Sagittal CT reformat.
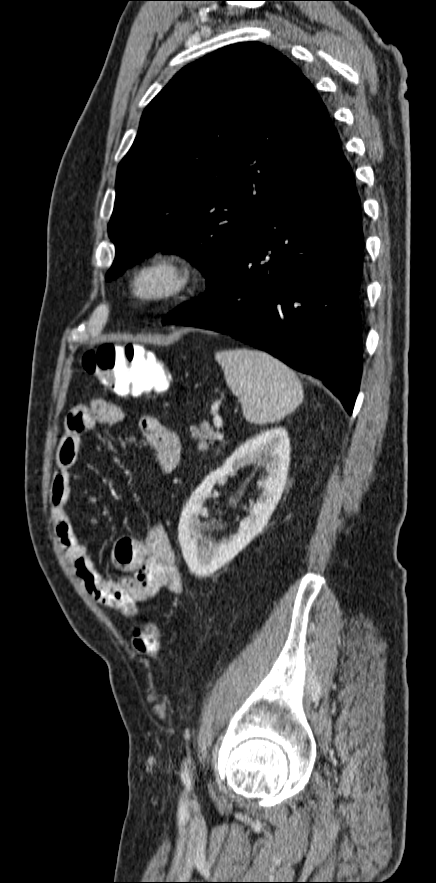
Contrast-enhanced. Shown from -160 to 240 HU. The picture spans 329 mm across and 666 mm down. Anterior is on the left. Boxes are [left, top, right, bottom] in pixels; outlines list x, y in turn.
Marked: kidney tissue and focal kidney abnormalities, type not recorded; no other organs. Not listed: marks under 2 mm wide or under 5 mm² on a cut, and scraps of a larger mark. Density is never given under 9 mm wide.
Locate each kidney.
Left kidney [177, 426, 292, 580].
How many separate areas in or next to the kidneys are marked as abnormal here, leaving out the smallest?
None.
The left kidney shows no marked abnormality here.